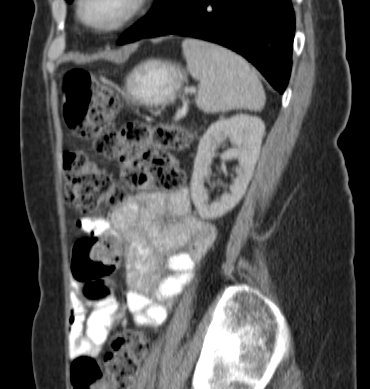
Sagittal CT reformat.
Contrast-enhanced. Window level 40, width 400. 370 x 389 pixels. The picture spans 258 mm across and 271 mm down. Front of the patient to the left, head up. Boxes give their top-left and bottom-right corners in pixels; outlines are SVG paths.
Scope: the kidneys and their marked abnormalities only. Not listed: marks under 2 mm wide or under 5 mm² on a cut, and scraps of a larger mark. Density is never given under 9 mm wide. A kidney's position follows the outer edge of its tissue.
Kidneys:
Left kidney tissue: outline M237 114H249L257 116L262 120L265 125V135L263 137L258 161L256 163L251 181L246 189L245 194L238 204L228 213L219 218L214 220L202 219L193 204L190 192V182L193 172V166L195 163L197 148L205 132L213 123L223 118H230Z.
No focal lesion is recorded in the left kidney on this cut.